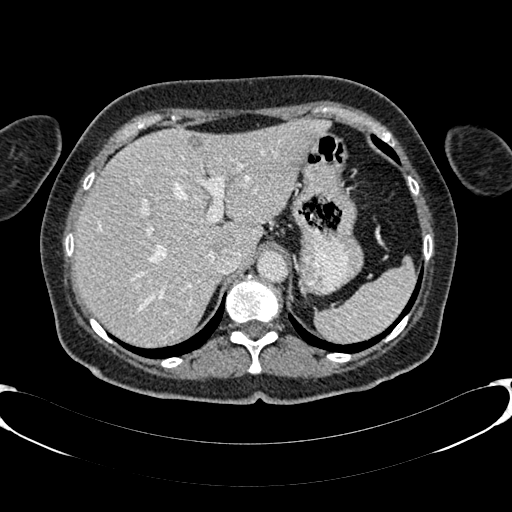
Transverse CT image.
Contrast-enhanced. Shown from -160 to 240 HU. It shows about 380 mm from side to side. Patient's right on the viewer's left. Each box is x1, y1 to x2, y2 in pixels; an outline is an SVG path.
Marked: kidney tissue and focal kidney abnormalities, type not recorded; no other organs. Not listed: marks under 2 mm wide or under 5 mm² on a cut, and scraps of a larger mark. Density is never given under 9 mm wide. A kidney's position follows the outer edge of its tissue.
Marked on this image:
The slice lies above the level of the kidney, by about 3 cm; no kidney tissue is cut.